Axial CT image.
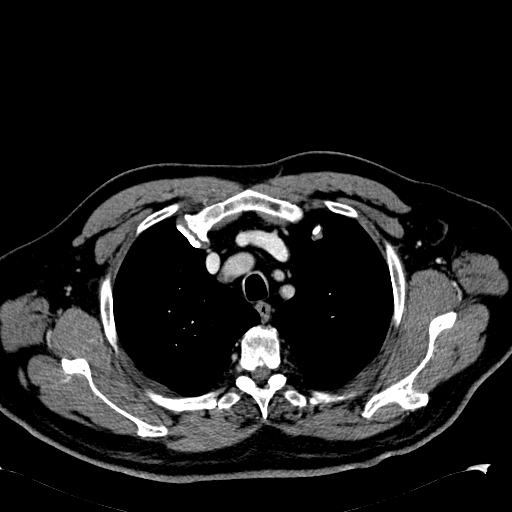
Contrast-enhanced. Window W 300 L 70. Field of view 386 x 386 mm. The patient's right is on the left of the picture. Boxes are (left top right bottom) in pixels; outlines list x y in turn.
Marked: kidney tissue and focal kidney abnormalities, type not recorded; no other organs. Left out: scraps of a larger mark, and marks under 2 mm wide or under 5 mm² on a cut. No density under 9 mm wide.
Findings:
No kidney is on this slice, which lies roughly 27 cm above the level of the kidney.